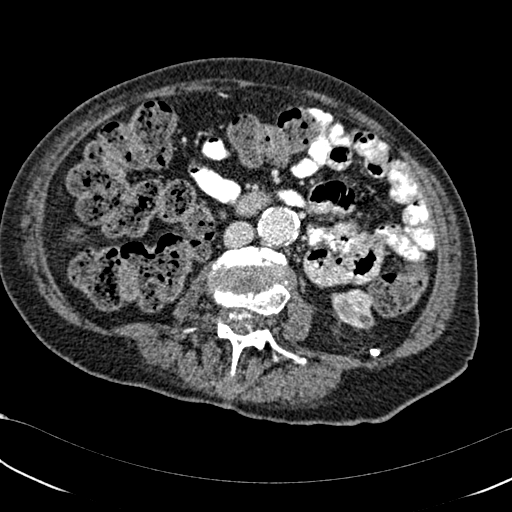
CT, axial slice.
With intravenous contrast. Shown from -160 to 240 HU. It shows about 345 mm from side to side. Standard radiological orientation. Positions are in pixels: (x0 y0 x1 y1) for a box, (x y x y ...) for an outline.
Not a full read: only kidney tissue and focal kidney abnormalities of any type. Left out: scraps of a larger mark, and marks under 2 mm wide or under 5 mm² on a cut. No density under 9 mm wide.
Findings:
No right kidney on this image. Left kidney tissue: outline (353 290 360 290 364 292 370 299 370 308 374 316 374 322 372 327 368 330 358 329 353 325 346 324 345 322 340 320 333 307 334 293 346 293), cut through its lower third.
Lesion of the left kidney, at (358 313 372 327); seen only at its margin on this cut.